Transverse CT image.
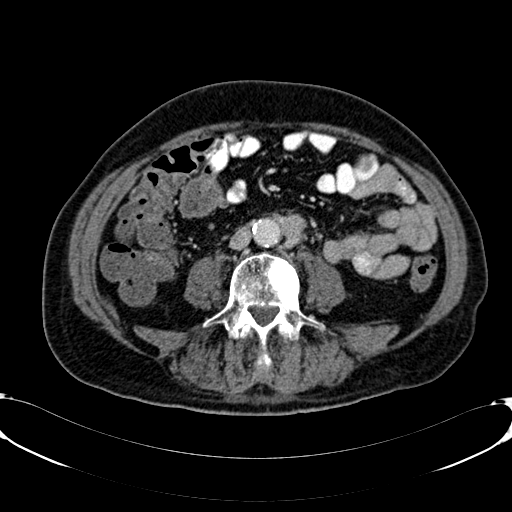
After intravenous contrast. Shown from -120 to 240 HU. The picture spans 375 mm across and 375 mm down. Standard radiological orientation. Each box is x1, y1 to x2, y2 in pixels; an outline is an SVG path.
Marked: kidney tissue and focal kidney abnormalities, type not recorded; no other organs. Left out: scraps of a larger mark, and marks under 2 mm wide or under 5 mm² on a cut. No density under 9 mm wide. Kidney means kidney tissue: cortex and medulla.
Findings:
This slice is less than 3 cm below the level of the kidneys and shows no kidney.